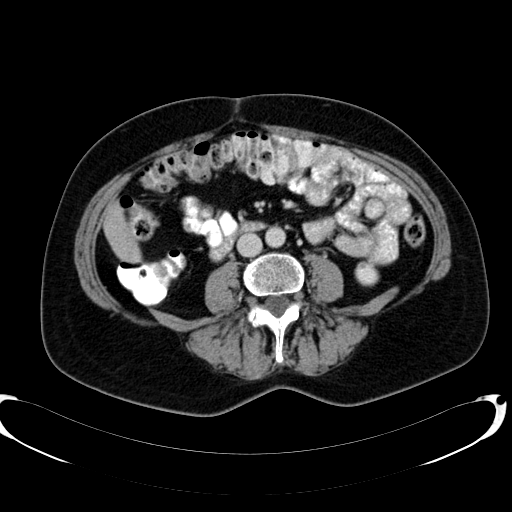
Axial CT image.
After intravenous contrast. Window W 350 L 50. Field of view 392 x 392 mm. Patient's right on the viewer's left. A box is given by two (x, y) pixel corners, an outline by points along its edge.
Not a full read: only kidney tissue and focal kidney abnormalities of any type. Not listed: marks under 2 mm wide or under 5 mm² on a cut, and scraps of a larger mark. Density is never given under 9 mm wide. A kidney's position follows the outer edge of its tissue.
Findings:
The right kidney is not seen on this cut. Left kidney tissue: (353, 261)-(381, 288); the slice crosses its lower pole.
No focal abnormality is marked in the left kidney on this image.